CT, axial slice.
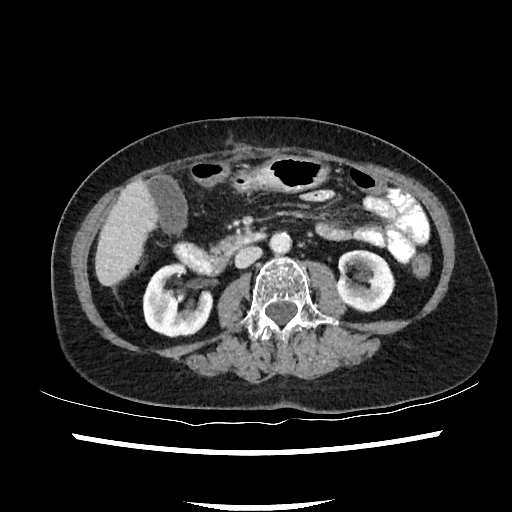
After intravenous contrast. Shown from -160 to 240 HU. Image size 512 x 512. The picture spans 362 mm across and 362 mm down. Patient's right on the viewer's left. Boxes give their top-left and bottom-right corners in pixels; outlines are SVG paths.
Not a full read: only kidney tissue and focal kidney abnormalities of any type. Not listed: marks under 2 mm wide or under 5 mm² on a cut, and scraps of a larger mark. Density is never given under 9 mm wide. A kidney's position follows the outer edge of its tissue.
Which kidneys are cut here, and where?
The right renal parenchyma is at x1=141 y1=263 x2=214 y2=338. Left kidney tissue: x1=335 y1=248 x2=396 y2=312.
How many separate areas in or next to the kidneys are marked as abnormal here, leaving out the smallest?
None.
No focal abnormality is recorded in either kidney on this cut.